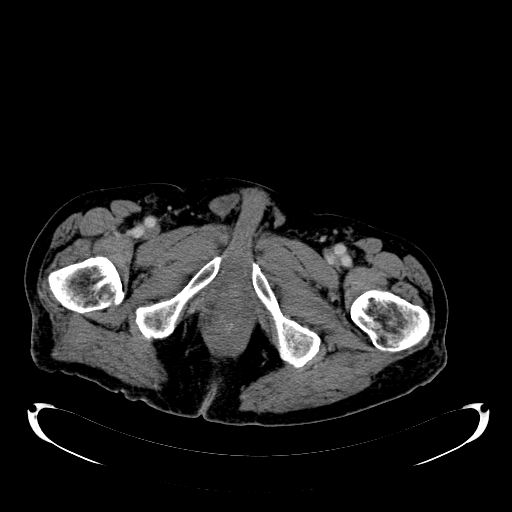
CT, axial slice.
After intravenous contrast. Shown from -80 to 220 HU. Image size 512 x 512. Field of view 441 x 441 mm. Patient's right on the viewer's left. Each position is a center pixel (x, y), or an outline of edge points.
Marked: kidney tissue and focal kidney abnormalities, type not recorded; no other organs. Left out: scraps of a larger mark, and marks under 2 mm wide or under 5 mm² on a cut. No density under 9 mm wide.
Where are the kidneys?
The slice lies below the level of the kidneys, by roughly 18 cm; no kidney tissue is cut.
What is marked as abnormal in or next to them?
None.